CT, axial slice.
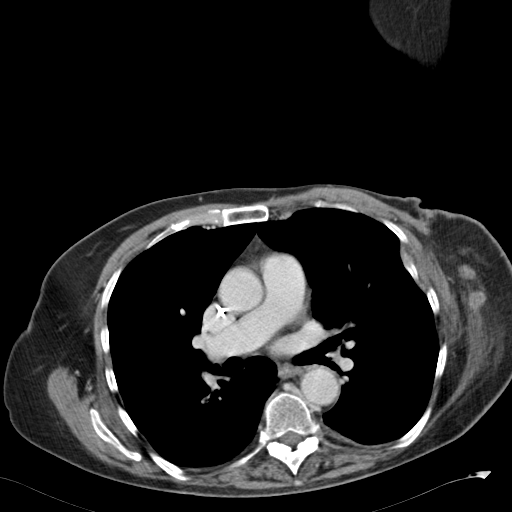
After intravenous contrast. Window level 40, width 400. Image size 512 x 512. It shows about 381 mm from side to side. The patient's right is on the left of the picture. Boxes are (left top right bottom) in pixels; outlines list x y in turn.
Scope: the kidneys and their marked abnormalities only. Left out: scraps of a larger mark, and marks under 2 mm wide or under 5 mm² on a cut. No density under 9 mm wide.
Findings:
This slice is about 11 cm above the level of the kidneys and shows no kidney.